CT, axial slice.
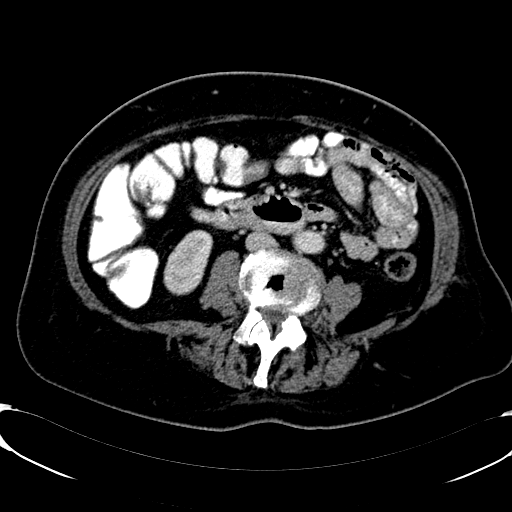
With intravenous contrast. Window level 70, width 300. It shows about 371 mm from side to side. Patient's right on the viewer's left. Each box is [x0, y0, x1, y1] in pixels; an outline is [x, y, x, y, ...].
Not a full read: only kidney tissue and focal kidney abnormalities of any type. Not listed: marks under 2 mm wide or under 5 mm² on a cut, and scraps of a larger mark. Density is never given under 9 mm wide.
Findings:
The right renal parenchyma is at [160, 228, 215, 298], cut through its lower pole. The left kidney is not seen on this cut.
No focal abnormality is marked in the right kidney on this image.